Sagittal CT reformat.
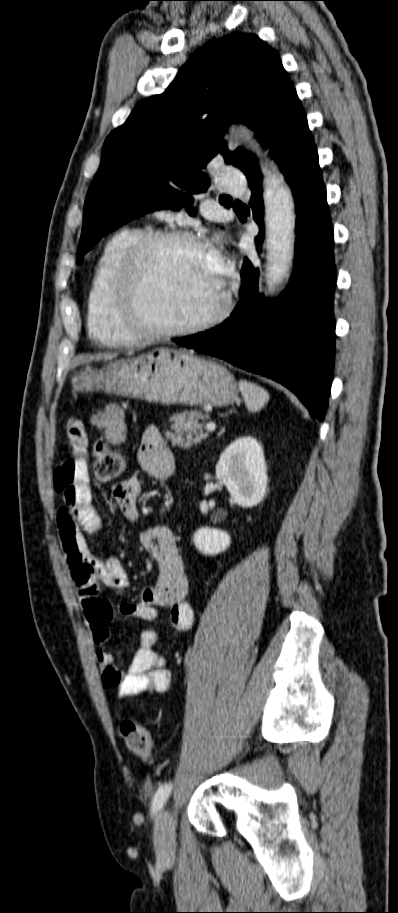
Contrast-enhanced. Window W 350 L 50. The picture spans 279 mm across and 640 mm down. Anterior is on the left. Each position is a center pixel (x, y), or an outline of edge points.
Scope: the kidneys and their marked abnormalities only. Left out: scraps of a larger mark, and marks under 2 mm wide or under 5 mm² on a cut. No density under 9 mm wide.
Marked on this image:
Left kidney tissue: in two parts, outline (201, 526) (218, 526) (227, 531) (231, 537) (229, 547) (217, 556) (203, 556) (200, 554) (193, 545) (193, 535) (194, 531) and outline (248, 434) (259, 441) (264, 451) (267, 466) (266, 494) (263, 497) (263, 500) (258, 505) (255, 505) (250, 508) (242, 507) (240, 505) (235, 505) (230, 498) (229, 489) (222, 483) (220, 479) (216, 479) (216, 466) (223, 451) (229, 446) (230, 443).
No focal abnormality is marked in the left kidney on this image.